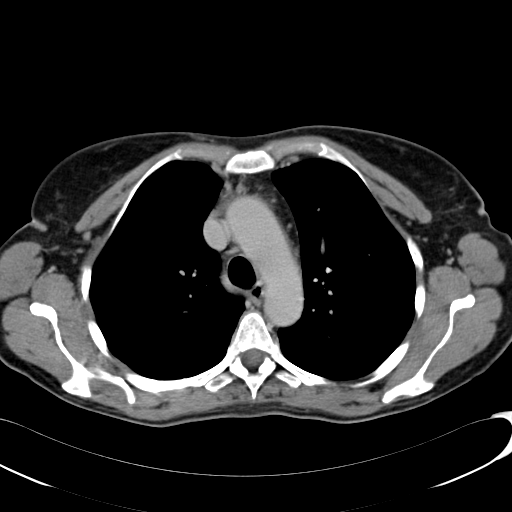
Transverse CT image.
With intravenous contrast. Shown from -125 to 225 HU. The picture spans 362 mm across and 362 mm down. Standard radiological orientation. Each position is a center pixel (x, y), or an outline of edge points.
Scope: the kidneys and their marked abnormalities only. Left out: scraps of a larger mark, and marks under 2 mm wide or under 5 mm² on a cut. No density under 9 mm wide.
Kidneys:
This slice is roughly 15 cm above the level of the kidneys and shows no kidney.